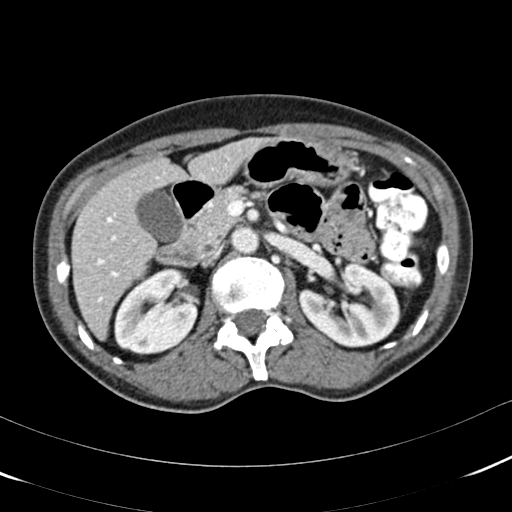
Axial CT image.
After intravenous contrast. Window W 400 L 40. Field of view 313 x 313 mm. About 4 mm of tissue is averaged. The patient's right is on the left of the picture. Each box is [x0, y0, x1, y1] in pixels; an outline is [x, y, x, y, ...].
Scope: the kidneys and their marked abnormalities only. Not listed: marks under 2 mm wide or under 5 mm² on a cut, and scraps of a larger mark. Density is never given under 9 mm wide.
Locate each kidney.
The right renal parenchyma is at [112, 268, 199, 357], cut through its mid portion. Left kidney [297, 263, 402, 349]; the slice crosses its mid portion.
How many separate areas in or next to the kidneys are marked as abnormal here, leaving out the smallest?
None.
No focal abnormality is marked in either kidney on this image.